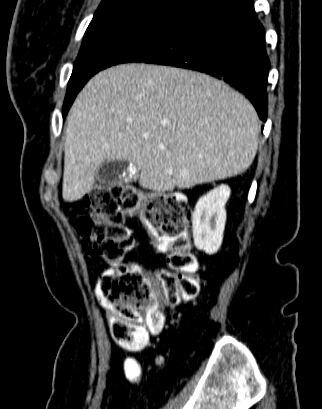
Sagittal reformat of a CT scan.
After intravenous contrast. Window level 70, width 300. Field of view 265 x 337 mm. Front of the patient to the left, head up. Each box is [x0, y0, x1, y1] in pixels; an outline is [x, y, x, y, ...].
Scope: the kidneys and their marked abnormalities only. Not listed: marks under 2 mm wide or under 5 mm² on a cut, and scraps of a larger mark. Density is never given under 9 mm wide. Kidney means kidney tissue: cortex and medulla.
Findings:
The right renal parenchyma is at [190, 184, 231, 255].
No abnormality is recorded in the right kidney on this cut.